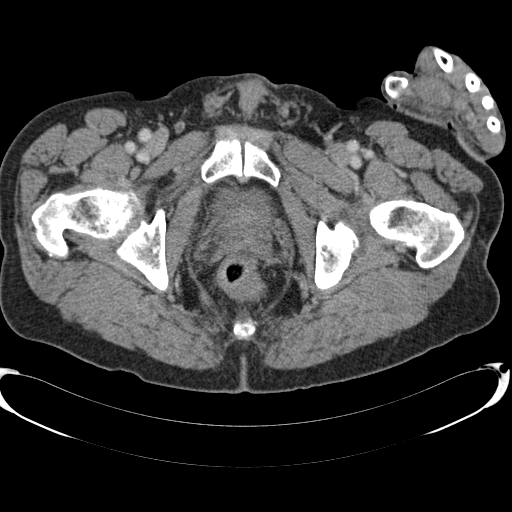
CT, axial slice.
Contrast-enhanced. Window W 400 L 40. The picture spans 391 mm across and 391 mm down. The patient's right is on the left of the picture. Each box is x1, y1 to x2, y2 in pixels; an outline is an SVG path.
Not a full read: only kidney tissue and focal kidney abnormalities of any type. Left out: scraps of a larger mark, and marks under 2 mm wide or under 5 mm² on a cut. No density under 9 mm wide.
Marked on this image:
The slice lies below the level of the kidneys, by roughly 19 cm; no kidney tissue is cut.